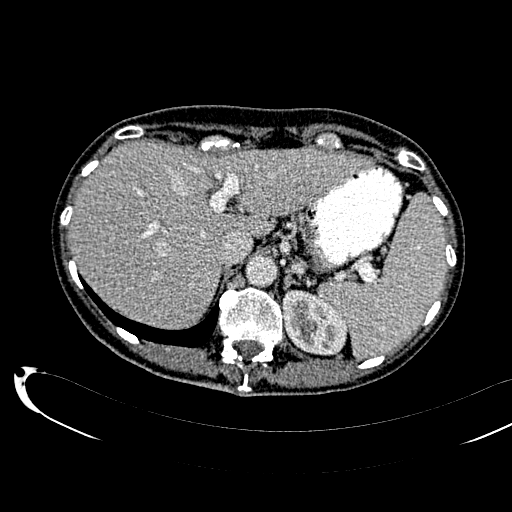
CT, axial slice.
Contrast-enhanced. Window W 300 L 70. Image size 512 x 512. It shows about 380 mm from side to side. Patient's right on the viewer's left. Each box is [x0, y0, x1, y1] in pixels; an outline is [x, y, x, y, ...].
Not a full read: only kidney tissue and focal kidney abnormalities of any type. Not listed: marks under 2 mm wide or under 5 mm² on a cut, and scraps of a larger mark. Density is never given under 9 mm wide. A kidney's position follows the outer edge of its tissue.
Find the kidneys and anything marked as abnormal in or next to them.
No right kidney on this image. Left kidney tissue: [281, 289, 348, 357], cut through its upper pole.
The left kidney shows no marked lesion here.